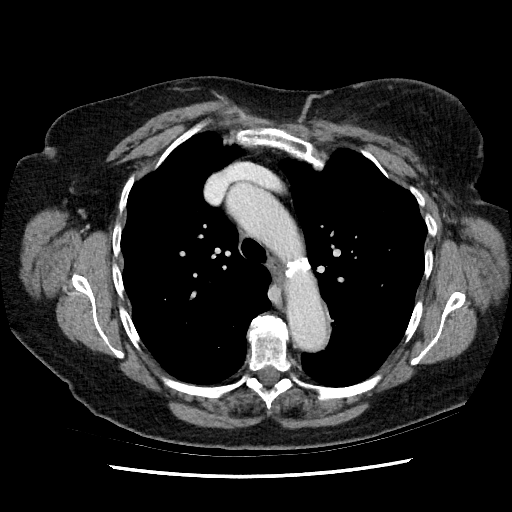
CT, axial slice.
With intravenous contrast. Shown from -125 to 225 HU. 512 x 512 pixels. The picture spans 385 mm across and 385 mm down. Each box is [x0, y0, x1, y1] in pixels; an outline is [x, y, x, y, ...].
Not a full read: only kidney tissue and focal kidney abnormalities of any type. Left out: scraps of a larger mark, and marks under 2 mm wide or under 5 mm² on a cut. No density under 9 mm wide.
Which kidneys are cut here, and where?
The slice lies above the level of the kidneys, by about 13 cm; no kidney tissue is cut.
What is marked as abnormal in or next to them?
None.